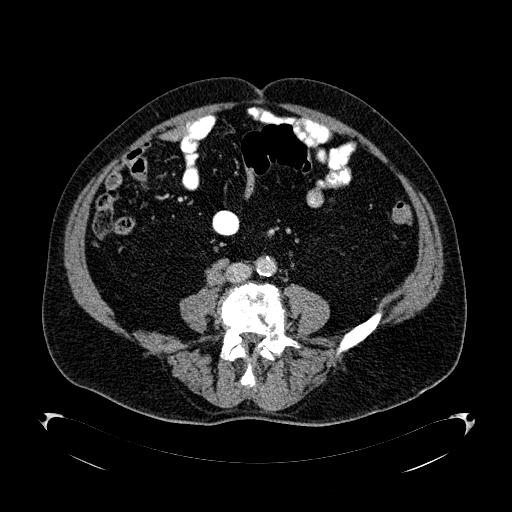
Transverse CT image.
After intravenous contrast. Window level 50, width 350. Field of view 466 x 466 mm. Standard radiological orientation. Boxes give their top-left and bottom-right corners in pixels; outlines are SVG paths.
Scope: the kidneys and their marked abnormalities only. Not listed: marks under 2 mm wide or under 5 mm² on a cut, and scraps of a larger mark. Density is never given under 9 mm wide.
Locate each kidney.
No kidney is on this slice, which lies about 4 cm below the level of the kidneys.
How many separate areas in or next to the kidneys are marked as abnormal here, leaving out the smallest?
None.